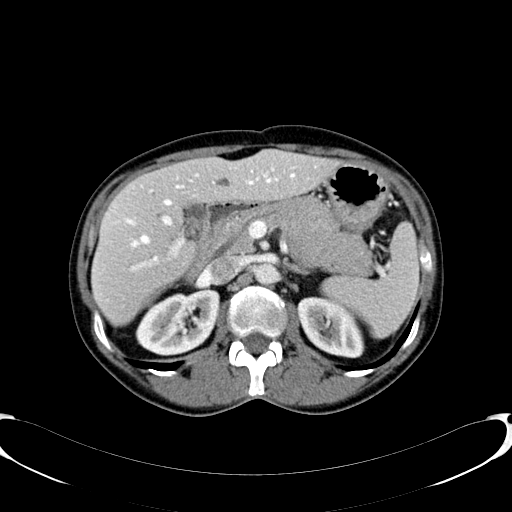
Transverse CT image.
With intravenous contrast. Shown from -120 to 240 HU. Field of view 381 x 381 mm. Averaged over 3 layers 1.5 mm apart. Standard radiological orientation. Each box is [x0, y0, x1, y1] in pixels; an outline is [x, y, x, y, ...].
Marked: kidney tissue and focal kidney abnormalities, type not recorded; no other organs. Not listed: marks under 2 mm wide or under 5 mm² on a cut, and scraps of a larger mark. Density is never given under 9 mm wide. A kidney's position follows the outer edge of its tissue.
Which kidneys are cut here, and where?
The right renal parenchyma is at [135, 288, 221, 358]. Left kidney tissue: [296, 296, 365, 360]; the slice crosses its upper third.
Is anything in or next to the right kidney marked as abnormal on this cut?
No. The right kidney shows no marked focal lesion here.
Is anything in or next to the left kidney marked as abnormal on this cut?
No. No focal abnormality is marked in the left kidney on this image.